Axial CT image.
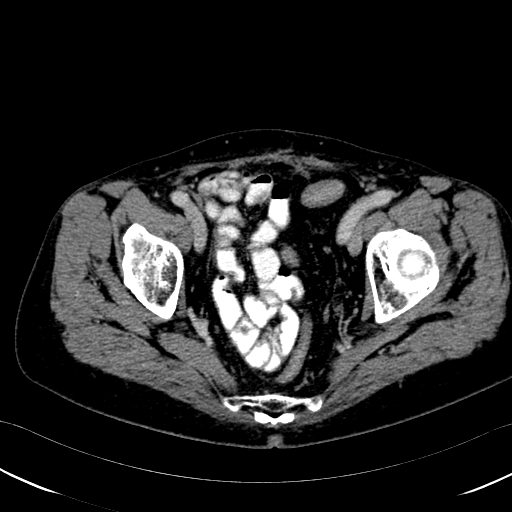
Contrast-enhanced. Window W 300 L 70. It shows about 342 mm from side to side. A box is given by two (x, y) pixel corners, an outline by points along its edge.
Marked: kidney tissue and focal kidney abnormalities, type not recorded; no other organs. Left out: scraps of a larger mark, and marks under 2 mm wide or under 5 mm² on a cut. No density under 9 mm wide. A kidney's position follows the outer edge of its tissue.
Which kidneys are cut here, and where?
The slice lies below the level of the kidneys, by roughly 11 cm; no kidney tissue is cut.
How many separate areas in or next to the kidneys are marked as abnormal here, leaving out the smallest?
None.